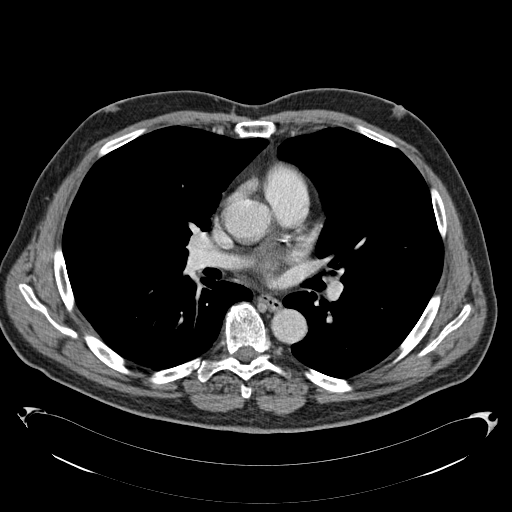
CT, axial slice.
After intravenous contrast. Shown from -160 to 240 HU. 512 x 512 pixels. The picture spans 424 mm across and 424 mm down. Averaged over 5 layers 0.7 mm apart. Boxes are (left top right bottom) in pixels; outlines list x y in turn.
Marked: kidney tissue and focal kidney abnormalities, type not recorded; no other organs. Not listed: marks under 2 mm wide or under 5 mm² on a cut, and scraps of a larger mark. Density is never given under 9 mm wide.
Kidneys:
This slice is roughly 14 cm above the level of the kidney and shows no kidney.